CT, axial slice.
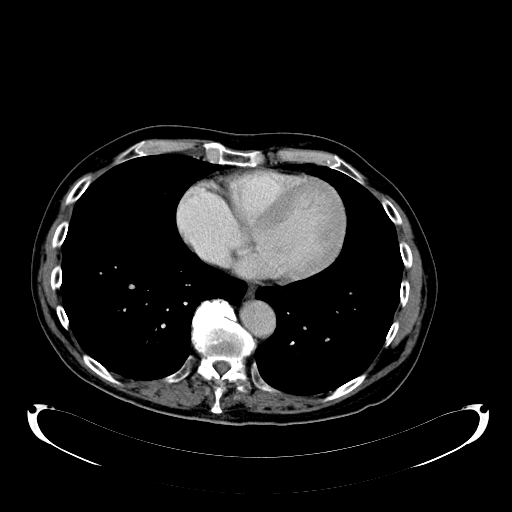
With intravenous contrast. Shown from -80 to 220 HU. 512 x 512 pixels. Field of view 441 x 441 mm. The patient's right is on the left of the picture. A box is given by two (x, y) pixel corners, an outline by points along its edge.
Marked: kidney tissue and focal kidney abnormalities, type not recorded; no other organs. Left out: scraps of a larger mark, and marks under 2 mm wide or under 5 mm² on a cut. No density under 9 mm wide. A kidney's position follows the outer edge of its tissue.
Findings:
No kidney is on this slice, which lies roughly 6 cm above the level of the kidneys.